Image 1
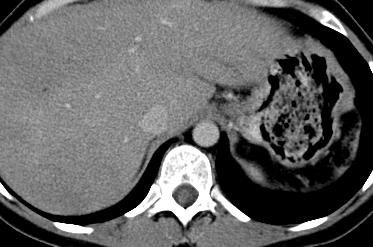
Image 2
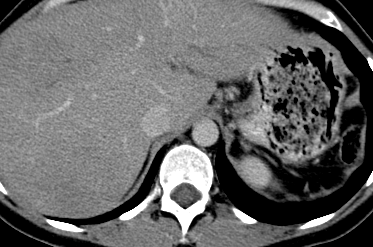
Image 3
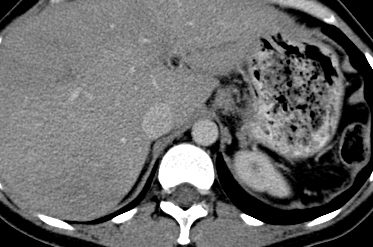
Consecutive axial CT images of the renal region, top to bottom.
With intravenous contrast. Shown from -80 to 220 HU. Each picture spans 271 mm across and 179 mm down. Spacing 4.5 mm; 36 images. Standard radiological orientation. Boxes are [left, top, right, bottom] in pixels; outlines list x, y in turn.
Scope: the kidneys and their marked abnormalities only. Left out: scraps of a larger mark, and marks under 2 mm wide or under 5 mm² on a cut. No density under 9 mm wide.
Left kidney: first seen on image 1. On image 3, left kidney [232, 148, 294, 199]. Images 1 to 3: no focal abnormality recorded.
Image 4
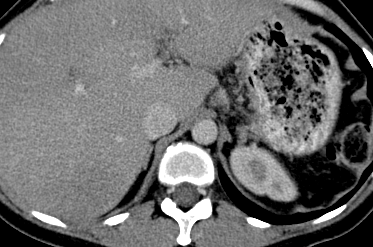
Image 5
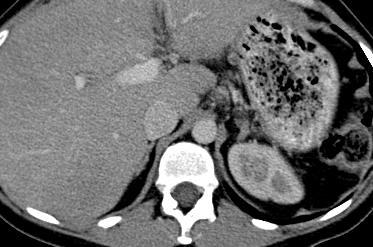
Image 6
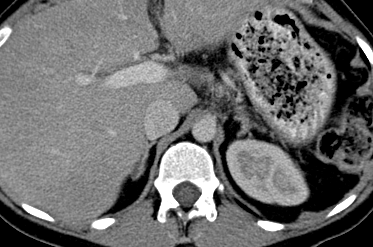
On image 6, left kidney [225, 139, 311, 208]. Images 4 to 6: no focal abnormality recorded.
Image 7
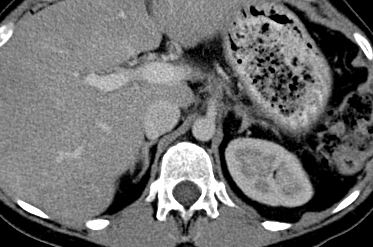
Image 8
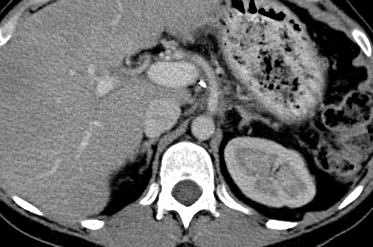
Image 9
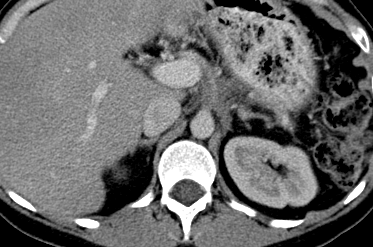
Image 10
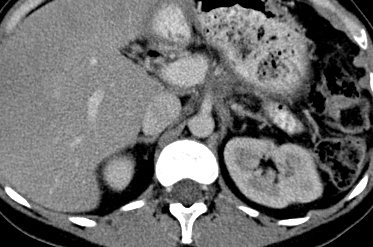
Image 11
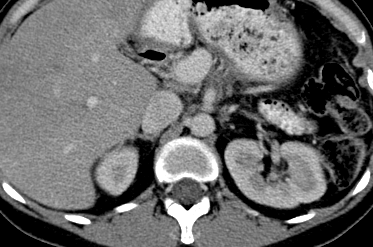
The right kidney comes into view on image 10. On image 10, right kidney [101, 153, 138, 193] and left kidney [221, 136, 325, 210]. No focal abnormality is marked on images 7 to 11.
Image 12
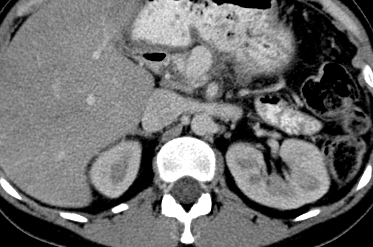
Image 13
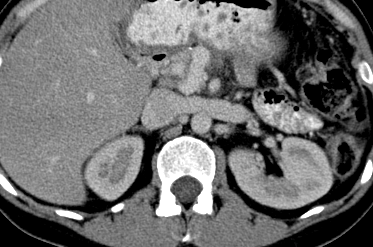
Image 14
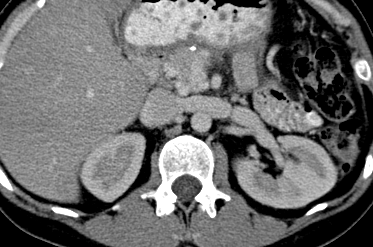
Image 13: right kidney [82, 134, 146, 203] and left kidney [226, 135, 336, 212]. No focal abnormality is marked on images 12 to 14.
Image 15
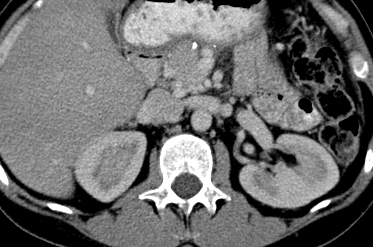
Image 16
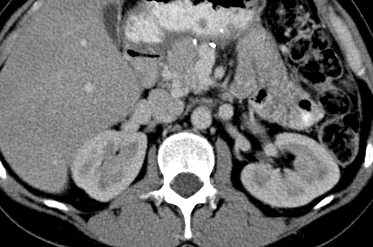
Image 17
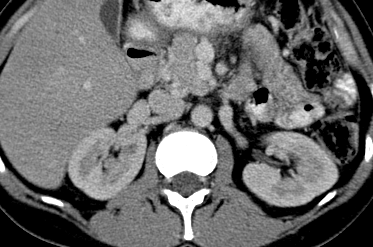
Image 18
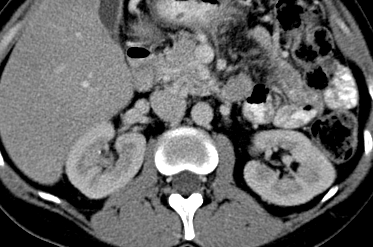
On image 15, right kidney [73, 130, 149, 204] and left kidney [237, 131, 341, 210]. Images 15 to 18: no focal abnormality recorded.
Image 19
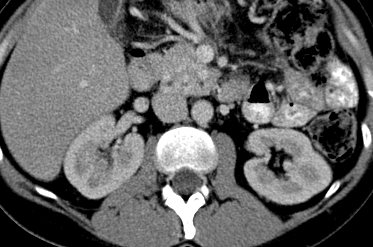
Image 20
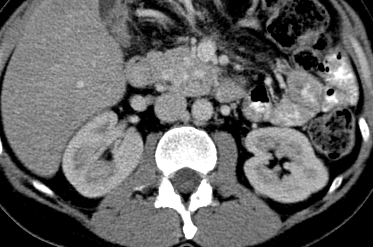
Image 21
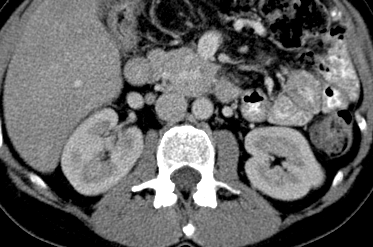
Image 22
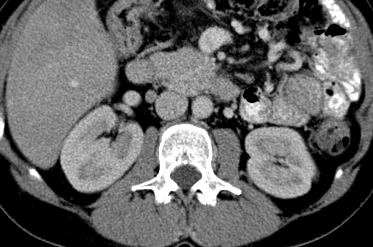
On image 22, right kidney [58, 103, 147, 196] and left kidney [243, 126, 318, 200]. No focal abnormality is marked on images 19 to 22.
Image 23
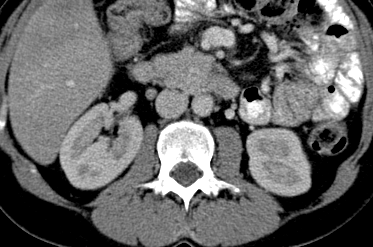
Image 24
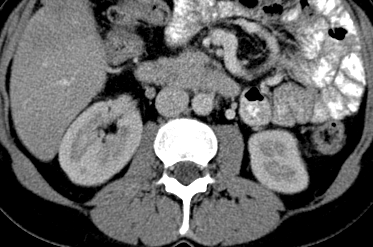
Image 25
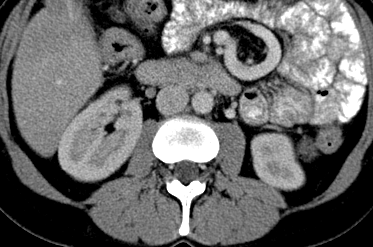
Image 24: right kidney [57, 99, 145, 188] and left kidney [245, 129, 311, 195]. Images 23 to 25: no focal abnormality recorded.
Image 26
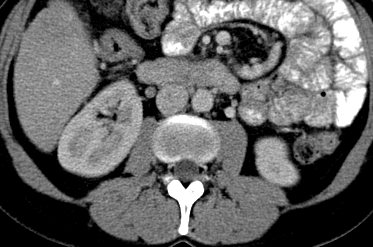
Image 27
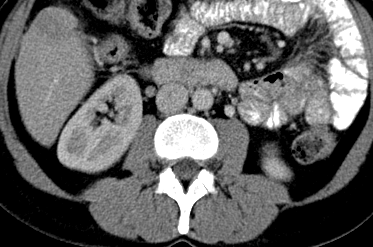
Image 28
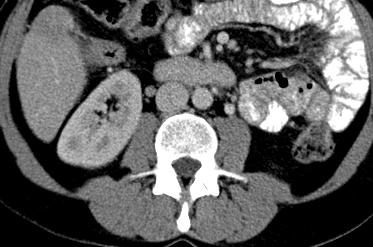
Image 26: right kidney [55, 77, 145, 180] and left kidney [253, 135, 301, 189]. Images 26 to 28: no focal abnormality recorded. Left kidney: last seen on image 27.
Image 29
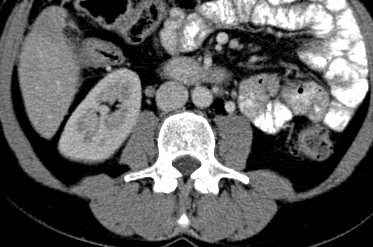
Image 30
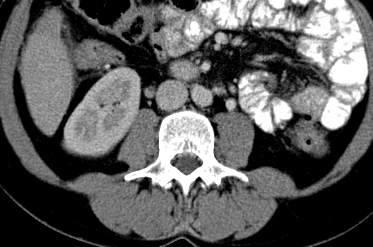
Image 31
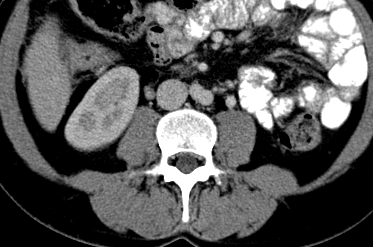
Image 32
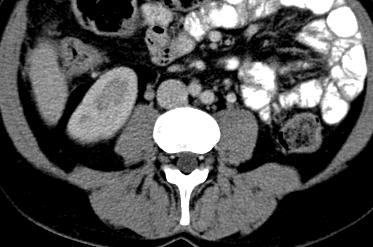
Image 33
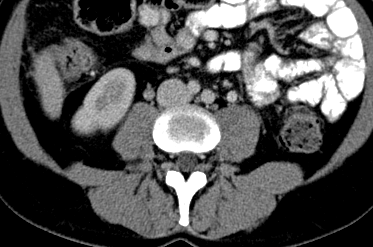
Image 33: right kidney [69, 66, 138, 138]. No focal abnormality is marked on images 29 to 33.
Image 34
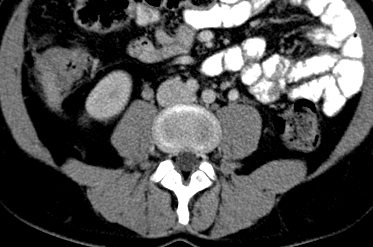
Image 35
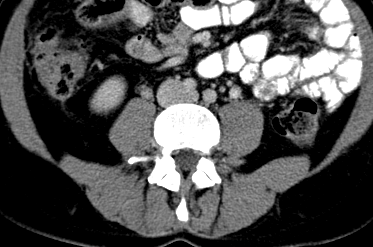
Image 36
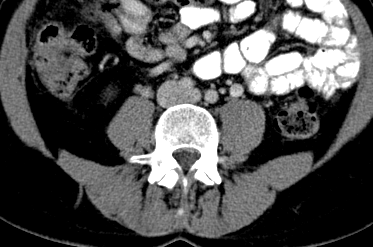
On image 35, right kidney [89, 73, 129, 116]. No focal abnormality is marked on images 34 to 36. The right kidney ends on image 35.
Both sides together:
Right kidney: about 14 cm long, about 240 mL of kidney tissue, no marked focal abnormalities.
The left kidney measures about 12 cm from pole to pole (tissue volume about 230 mL), with no marked focal abnormalities.